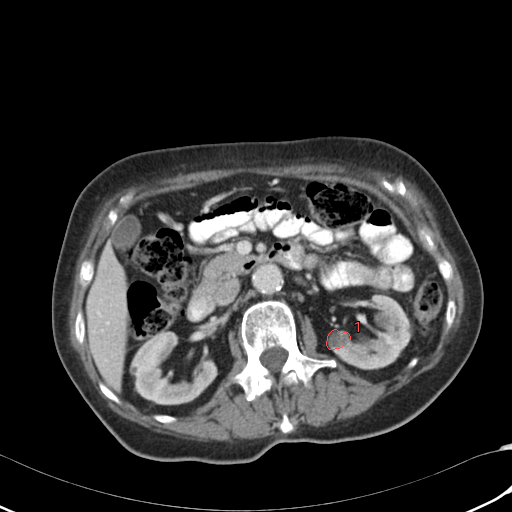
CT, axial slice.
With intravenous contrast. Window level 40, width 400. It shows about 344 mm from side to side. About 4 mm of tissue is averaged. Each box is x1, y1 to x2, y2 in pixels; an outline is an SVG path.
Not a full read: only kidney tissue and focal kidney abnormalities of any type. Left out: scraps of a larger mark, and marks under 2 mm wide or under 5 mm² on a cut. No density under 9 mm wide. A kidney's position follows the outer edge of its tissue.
Right kidney tissue: outline M162 333H174L178 339L177 345L170 352L162 364V375L168 378L173 384L181 385L191 383L196 377V375L203 371L204 364L206 361H212L216 367V377L191 402H187L180 405H159L156 402H153L143 397L136 389L133 375L136 372V368L132 367L133 361L139 349L151 337L158 336Z. Left kidney tissue: outline M375 295L387 296L394 300L402 308L410 323L408 331L412 336L399 356L390 365L379 369H363L344 362L332 349L341 346L349 339L354 342L362 343L370 342L375 338L377 332L388 319V318L385 316L379 317L375 309L371 306V299Z, cut through its middle third.
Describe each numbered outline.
1. Abnormality of the left kidney, medial part, 1.5 x 1.1 cm, attenuation near 30 HU, hypodense to the adjacent parenchyma (105 HU).
Marked but not outlined on the picture:
Right renal abnormality, at x1=131 y1=366 x2=137 y2=375; under 5 mm on this cut.
Abnormality of the left kidney, at x1=374 y1=315 x2=389 y2=328; only its edge is cut here.
Abnormality of the left kidney, lateral part, 0.7 x 0.4 cm, at x1=407 y1=323 x2=415 y2=336.